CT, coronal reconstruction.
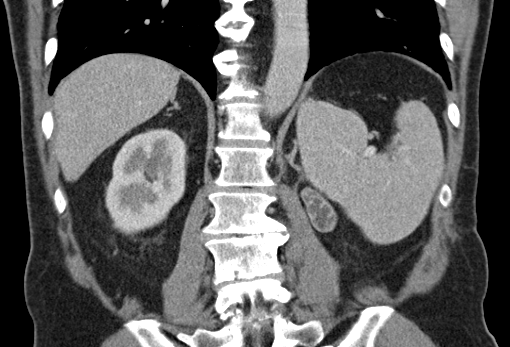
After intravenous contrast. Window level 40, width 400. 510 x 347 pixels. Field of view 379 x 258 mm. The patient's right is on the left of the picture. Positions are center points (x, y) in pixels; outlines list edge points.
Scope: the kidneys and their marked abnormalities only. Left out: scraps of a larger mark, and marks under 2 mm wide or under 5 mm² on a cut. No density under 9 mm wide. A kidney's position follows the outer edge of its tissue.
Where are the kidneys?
Right kidney tissue: outline (152, 129) (172, 130) (178, 134) (184, 141) (187, 157) (185, 165) (184, 191) (181, 198) (169, 211) (164, 220) (151, 228) (147, 228) (143, 231) (139, 231) (133, 234) (128, 234) (118, 229) (115, 225) (115, 222) (107, 207) (107, 188) (114, 176) (114, 162) (122, 147) (128, 140) (135, 135). No left kidney on this image.
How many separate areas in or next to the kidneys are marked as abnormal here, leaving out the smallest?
None.
No focal abnormality is marked in the right kidney on this image.